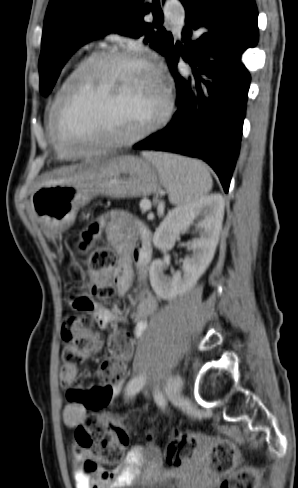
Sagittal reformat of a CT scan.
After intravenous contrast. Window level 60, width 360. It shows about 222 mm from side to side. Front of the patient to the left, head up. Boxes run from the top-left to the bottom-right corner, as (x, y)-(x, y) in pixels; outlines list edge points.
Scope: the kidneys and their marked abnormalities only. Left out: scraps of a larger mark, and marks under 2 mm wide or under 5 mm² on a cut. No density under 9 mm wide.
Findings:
Left kidney tissue: (148, 191)-(227, 302).
No focal abnormality is recorded in the left kidney on this cut.